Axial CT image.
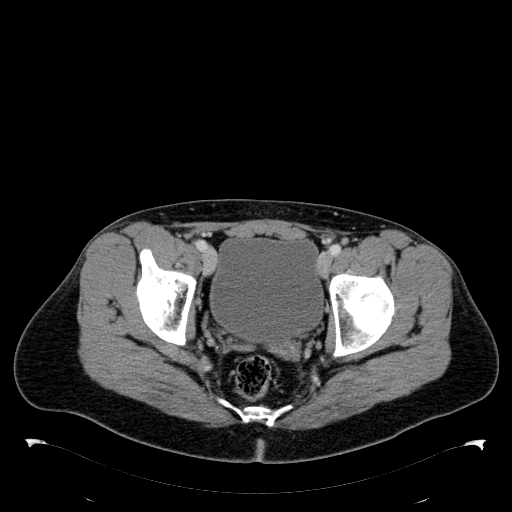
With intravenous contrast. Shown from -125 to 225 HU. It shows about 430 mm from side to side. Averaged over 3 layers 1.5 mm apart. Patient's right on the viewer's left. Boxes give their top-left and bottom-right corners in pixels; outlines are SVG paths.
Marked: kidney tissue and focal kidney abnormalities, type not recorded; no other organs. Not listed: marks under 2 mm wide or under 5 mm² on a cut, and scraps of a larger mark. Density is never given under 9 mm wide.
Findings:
This slice is roughly 18 cm below the level of the kidneys and shows no kidney.